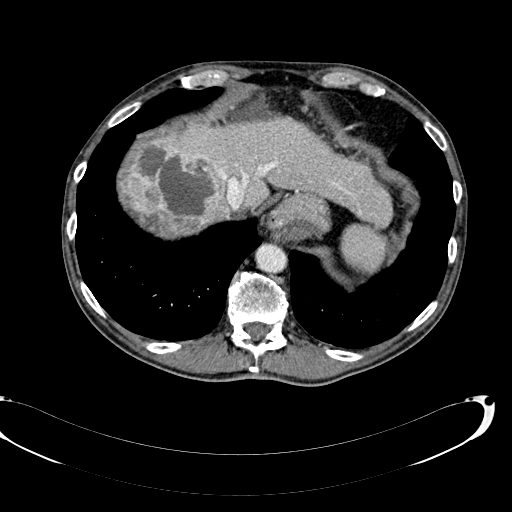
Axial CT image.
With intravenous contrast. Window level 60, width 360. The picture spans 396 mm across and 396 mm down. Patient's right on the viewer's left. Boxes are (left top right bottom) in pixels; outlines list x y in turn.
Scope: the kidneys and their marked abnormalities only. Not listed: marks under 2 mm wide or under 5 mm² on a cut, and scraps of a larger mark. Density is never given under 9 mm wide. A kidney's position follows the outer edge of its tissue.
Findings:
The slice lies above the level of the kidney, by roughly 3 cm; no kidney tissue is cut.